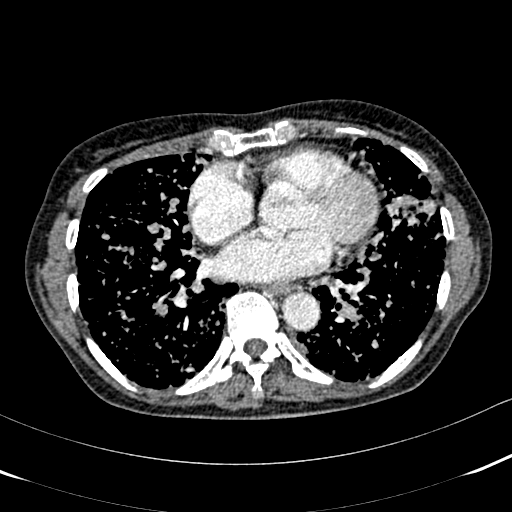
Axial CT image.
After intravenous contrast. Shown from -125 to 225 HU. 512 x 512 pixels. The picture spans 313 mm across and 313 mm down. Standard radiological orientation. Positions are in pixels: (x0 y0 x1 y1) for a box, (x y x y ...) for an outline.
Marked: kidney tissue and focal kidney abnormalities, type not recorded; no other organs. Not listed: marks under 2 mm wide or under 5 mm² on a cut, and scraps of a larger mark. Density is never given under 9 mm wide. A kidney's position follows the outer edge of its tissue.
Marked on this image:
The slice lies above the level of the kidneys, by about 7 cm; no kidney tissue is cut.